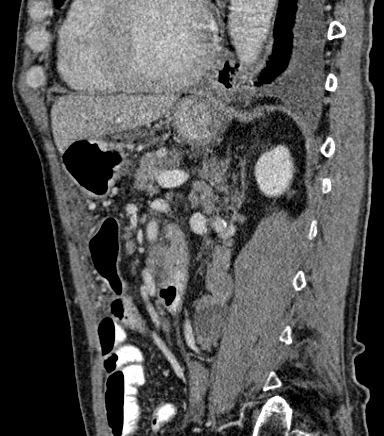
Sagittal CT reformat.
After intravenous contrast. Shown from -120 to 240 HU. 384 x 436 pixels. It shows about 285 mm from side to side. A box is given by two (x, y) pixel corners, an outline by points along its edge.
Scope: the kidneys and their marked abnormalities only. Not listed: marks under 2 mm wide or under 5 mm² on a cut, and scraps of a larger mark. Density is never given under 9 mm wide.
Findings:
The left renal parenchyma is at (255, 144)-(296, 201).
The left kidney shows no marked abnormality here.